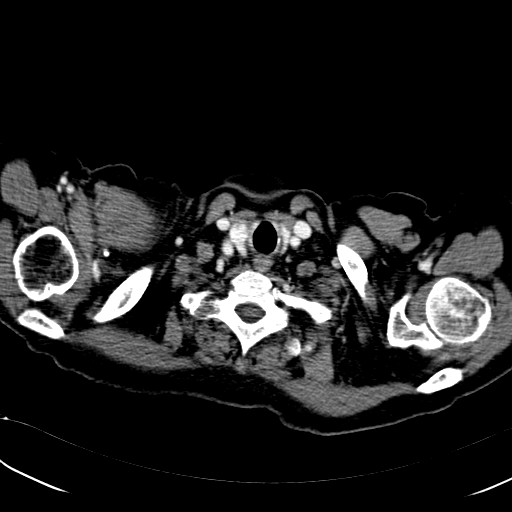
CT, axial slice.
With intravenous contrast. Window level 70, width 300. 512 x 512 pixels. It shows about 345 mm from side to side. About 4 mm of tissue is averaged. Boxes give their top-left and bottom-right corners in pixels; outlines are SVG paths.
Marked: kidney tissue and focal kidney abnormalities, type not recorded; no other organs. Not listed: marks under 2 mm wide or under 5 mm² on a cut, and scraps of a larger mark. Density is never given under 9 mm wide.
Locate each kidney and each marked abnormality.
No kidney is on this slice, which lies roughly 26 cm above the level of the kidney.